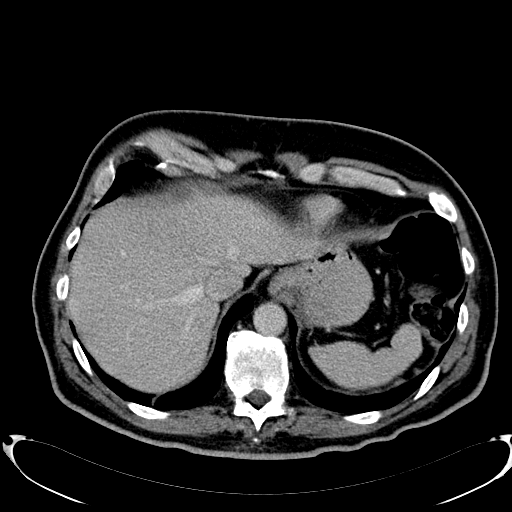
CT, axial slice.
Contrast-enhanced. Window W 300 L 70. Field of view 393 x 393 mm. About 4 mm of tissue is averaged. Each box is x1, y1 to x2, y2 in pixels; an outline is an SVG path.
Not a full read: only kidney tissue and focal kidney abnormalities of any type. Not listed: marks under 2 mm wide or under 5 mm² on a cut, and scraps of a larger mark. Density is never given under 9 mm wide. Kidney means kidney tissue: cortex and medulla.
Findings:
No kidney is on this slice, which lies roughly 5 cm above the level of the kidneys.